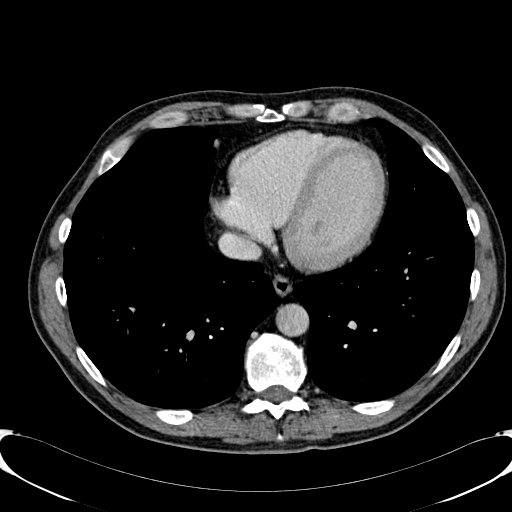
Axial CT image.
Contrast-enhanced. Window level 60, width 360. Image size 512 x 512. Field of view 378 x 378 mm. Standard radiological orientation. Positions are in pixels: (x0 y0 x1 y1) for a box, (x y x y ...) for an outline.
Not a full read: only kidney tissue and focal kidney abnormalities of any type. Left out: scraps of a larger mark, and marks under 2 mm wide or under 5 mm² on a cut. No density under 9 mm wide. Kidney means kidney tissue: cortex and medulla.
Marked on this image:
No kidney is on this slice, which lies about 8 cm above the level of the kidney.